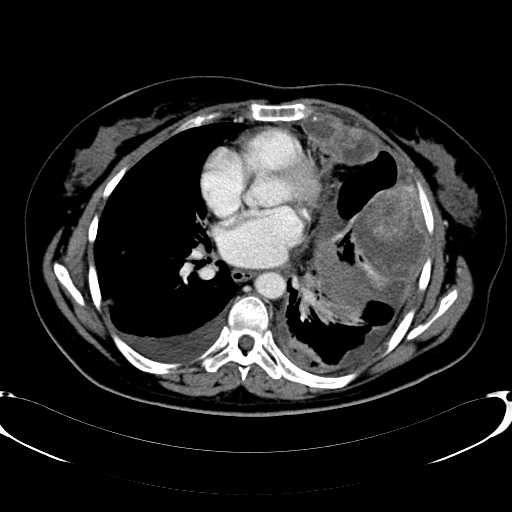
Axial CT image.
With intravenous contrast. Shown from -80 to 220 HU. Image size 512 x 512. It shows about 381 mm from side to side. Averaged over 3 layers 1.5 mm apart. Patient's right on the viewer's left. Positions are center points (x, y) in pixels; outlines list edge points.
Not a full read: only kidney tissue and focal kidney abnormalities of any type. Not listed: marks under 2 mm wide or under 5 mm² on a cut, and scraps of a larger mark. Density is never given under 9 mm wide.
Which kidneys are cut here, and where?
No kidney is on this slice, which lies about 9 cm above the level of the kidneys.
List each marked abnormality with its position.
None.